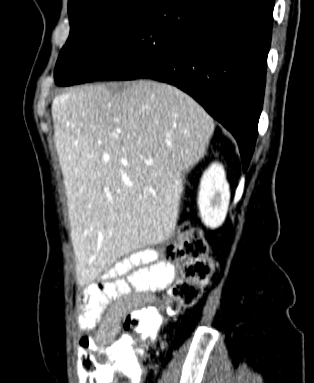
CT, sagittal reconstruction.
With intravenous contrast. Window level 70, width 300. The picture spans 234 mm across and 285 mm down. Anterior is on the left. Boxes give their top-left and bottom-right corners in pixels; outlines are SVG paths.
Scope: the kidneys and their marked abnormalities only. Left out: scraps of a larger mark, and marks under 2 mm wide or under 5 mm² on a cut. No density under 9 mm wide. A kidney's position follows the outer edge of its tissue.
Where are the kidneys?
Right kidney tissue: outline M215 161L222 165L226 173V178L230 189V206L227 211L226 218L222 224L216 228H211L209 226H206L200 217L198 206V192L200 188L202 175L206 169Z.
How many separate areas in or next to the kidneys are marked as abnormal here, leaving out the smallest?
None.
No abnormality is recorded in the right kidney on this cut.